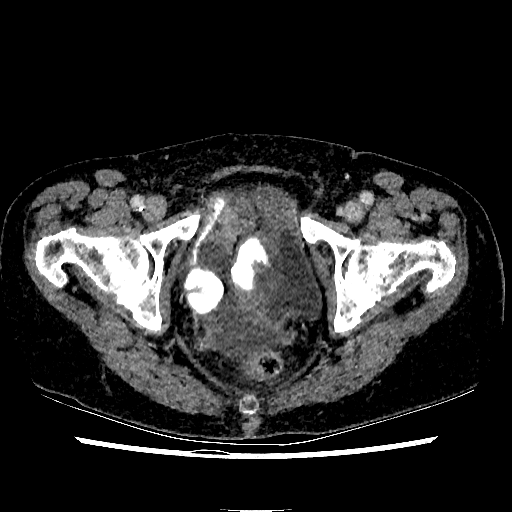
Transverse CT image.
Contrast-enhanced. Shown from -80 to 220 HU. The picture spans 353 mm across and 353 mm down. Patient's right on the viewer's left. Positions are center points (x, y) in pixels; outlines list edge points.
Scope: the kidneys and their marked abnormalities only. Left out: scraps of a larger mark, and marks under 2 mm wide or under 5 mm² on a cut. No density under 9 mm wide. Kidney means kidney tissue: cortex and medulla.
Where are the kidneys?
This slice is roughly 16 cm below the level of the kidneys and shows no kidney.
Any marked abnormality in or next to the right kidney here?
No.
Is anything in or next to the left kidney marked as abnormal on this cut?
No.